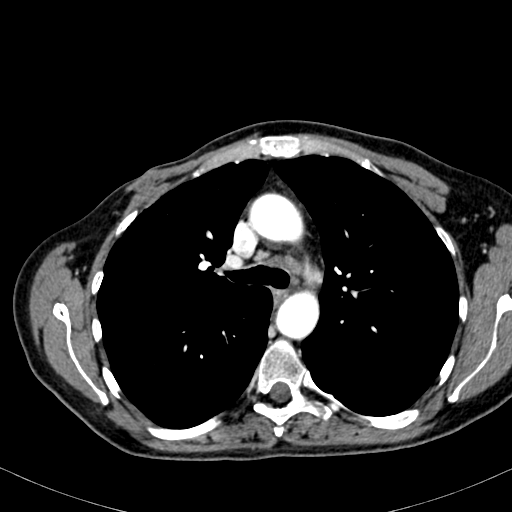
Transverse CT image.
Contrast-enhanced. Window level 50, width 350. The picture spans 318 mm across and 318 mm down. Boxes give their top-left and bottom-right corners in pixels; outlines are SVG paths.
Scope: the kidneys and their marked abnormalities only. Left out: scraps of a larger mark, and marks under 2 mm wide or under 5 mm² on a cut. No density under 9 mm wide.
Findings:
No kidney is on this slice, which lies roughly 16 cm above the level of the kidneys.